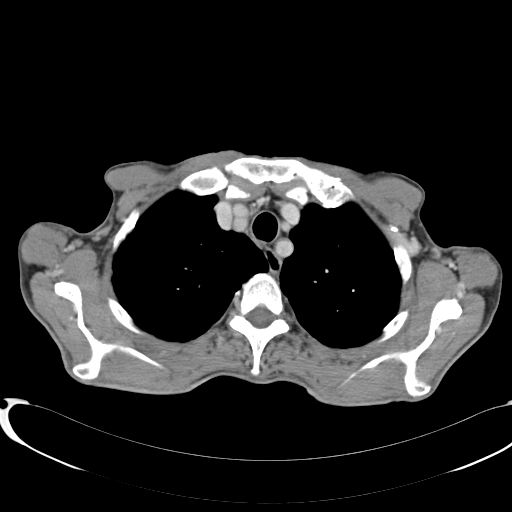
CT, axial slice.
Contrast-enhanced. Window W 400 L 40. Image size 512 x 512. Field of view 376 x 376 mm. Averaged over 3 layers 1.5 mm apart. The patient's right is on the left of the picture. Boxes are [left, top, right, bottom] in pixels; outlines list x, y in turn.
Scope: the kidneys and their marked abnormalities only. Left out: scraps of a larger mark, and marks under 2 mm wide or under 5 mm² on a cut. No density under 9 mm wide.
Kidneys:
The slice lies above the level of the kidneys, by roughly 22 cm; no kidney tissue is cut.